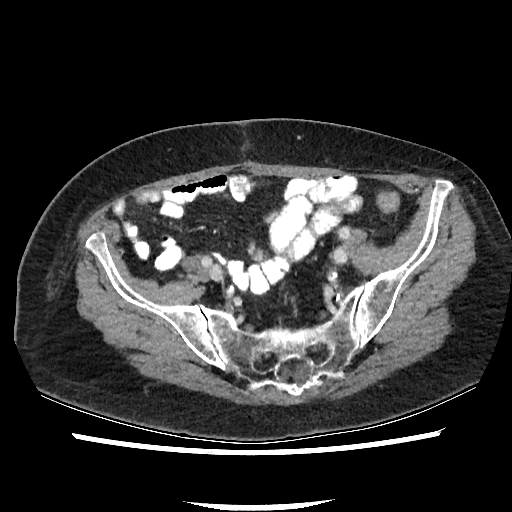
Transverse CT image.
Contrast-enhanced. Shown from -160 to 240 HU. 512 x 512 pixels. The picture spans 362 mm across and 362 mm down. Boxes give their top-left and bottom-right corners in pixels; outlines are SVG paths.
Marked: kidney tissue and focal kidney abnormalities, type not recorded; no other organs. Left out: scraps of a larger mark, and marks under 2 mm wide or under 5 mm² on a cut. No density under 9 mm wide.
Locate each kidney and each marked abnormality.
The slice lies below the level of the kidneys, by about 8 cm; no kidney tissue is cut.